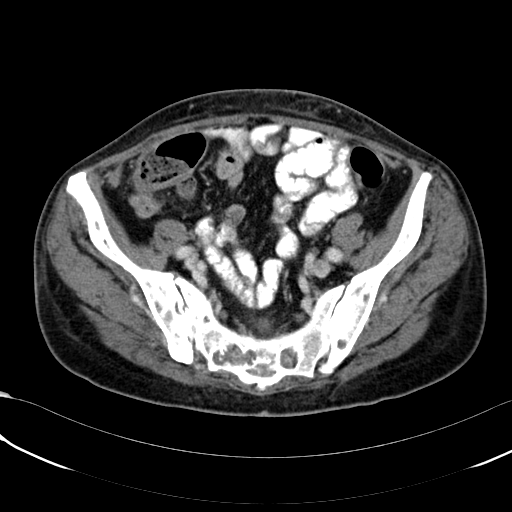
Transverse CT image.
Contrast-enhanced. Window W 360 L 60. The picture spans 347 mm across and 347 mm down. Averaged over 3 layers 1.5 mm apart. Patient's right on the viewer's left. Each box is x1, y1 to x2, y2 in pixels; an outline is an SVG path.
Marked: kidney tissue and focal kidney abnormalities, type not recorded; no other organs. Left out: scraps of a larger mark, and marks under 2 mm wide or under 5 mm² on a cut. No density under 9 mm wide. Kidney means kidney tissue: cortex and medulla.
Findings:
This slice is roughly 7 cm below the level of the kidneys and shows no kidney.